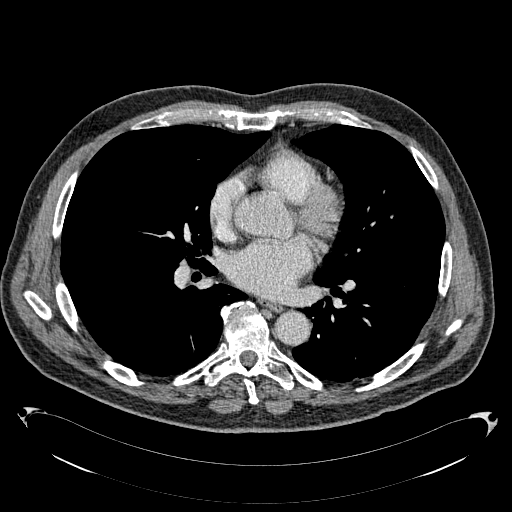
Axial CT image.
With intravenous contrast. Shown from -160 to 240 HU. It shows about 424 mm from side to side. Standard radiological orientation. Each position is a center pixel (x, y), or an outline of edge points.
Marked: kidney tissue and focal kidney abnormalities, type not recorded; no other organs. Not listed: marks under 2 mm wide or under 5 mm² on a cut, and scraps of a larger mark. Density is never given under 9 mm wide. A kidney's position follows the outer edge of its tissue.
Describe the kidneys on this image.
This slice is about 12 cm above the level of the kidney and shows no kidney.